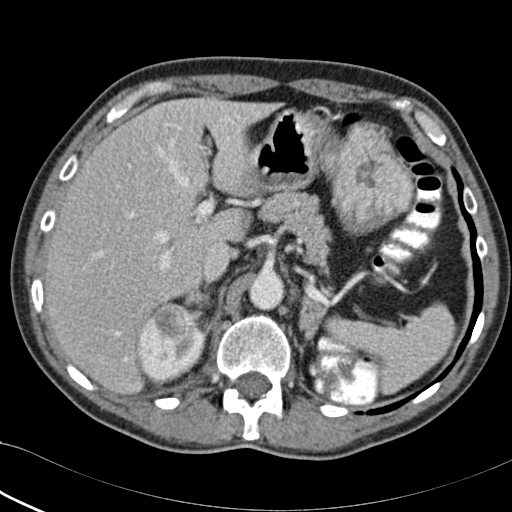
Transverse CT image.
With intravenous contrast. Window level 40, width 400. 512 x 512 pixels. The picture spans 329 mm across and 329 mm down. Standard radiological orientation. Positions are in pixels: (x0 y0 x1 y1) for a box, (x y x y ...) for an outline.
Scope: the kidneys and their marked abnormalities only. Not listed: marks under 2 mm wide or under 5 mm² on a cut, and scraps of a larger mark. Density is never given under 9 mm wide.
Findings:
Right kidney tissue: outline (167 304 177 304 179 306 183 306 190 309 196 323 197 330 202 338 202 348 199 357 192 366 184 373 176 377 158 379 150 376 142 363 142 336 144 326 150 321 154 316 156 324 162 329 167 331 172 331 175 328 176 324 174 315 175 314 173 313 174 311 172 309 168 309 169 308 166 307); the slice crosses its upper pole. No left kidney on this image.
16 x 14 mm lesion of the right kidney, anterior part, at (154 307 177 332); average density 45 HU, darker than the nearby kidney tissue (about 115 HU).